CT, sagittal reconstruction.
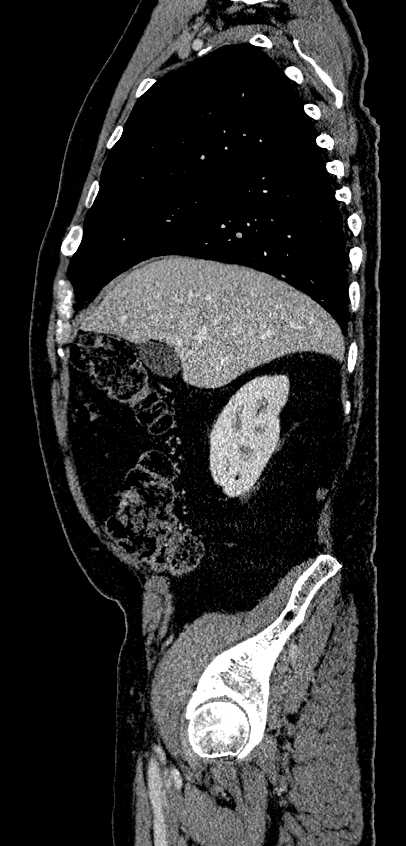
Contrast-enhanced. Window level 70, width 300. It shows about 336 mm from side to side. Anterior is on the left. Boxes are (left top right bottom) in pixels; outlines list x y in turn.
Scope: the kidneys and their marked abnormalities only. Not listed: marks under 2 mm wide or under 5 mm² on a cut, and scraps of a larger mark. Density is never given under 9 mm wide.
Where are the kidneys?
Right kidney tissue: (208 373 291 498).
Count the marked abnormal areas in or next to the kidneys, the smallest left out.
One.
- Right renal lesion, at (234 475 240 481); under 5 mm on this cut.